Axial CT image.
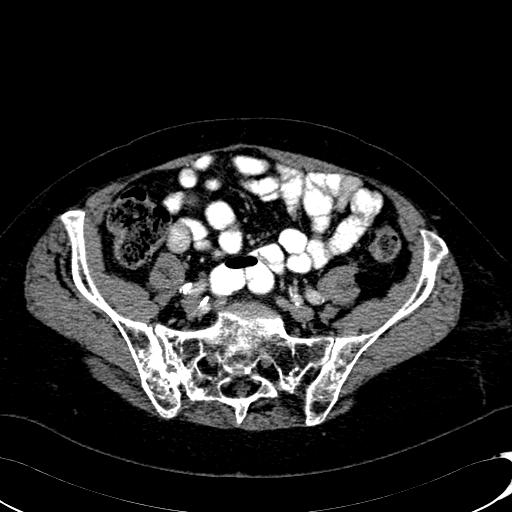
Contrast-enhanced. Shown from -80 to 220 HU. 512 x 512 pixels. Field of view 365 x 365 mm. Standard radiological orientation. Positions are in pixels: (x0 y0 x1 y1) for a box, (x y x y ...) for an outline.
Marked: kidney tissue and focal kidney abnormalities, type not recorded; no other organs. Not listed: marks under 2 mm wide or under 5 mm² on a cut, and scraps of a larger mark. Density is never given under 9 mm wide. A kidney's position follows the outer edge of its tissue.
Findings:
No kidney is on this slice, which lies about 5 cm below the level of the kidneys.